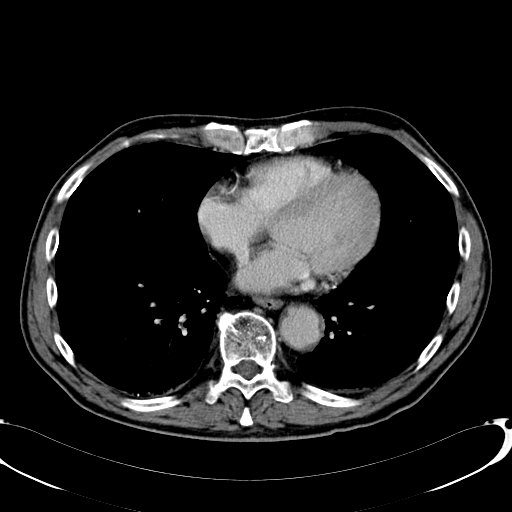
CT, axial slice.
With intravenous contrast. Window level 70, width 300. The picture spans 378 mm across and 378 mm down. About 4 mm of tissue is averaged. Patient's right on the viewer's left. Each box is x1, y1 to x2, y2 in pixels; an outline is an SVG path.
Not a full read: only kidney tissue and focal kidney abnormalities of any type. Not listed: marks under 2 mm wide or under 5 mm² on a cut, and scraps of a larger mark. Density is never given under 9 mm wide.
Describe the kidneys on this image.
No kidney is on this slice, which lies roughly 10 cm above the level of the kidneys.